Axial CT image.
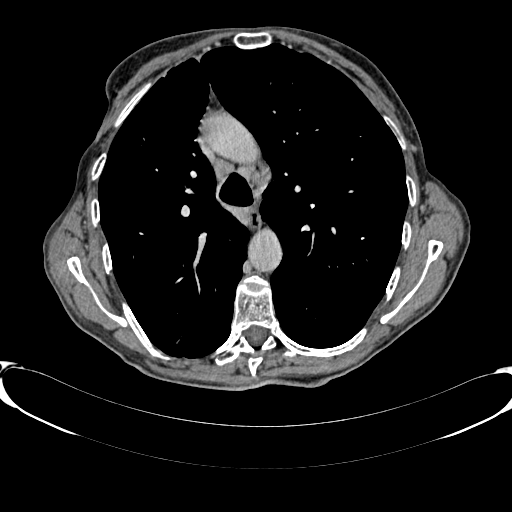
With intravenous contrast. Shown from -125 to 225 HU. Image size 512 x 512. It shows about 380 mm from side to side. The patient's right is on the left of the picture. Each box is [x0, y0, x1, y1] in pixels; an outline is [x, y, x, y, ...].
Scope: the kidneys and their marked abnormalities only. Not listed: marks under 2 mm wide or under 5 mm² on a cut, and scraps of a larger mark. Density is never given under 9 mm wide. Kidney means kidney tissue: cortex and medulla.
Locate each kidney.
No kidney is on this slice, which lies roughly 14 cm above the level of the kidneys.
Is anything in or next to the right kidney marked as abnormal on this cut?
No.
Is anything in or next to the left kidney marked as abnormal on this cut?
No.